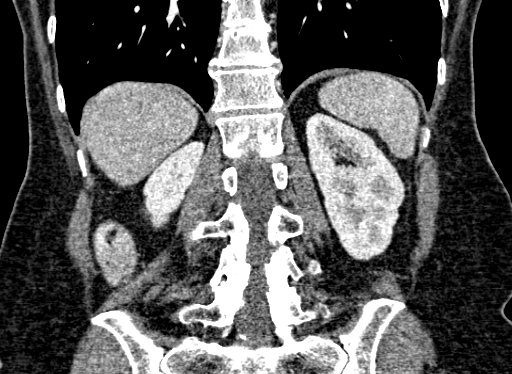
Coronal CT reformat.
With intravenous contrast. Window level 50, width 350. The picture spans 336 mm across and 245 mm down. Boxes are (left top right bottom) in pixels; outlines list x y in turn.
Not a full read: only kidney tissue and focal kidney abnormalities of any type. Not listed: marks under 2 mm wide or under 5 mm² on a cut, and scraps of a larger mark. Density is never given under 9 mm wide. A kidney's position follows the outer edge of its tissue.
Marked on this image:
The right renal parenchyma is at (142 140 206 229). The left renal parenchyma is at (304 111 406 261).
No focal abnormality is marked in either kidney on this image.